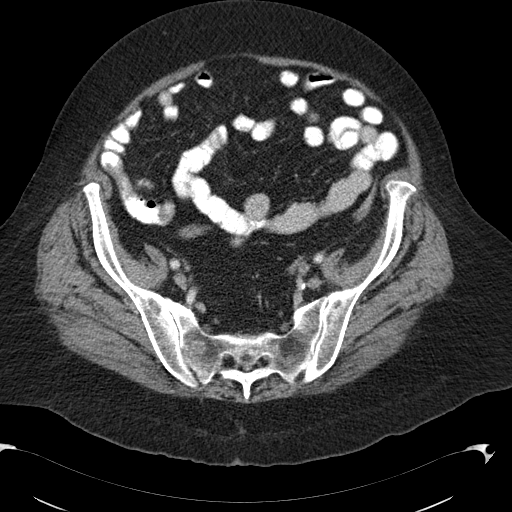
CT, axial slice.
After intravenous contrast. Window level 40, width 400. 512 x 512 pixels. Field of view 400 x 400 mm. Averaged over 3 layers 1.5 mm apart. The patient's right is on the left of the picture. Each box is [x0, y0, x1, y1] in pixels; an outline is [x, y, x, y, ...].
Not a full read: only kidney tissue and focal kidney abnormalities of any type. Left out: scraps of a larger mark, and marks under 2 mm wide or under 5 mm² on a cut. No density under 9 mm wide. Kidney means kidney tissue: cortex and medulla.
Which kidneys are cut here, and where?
No kidney is on this slice, which lies about 9 cm below the level of the kidneys.
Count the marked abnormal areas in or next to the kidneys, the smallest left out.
None.